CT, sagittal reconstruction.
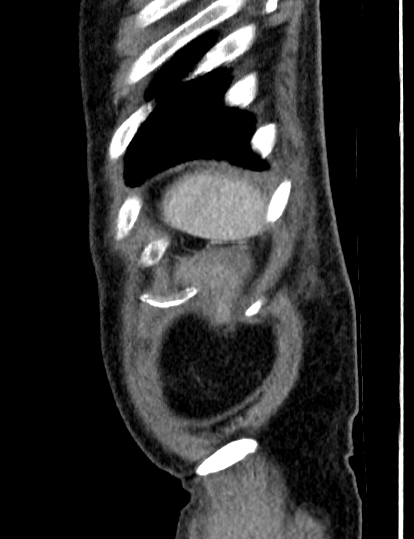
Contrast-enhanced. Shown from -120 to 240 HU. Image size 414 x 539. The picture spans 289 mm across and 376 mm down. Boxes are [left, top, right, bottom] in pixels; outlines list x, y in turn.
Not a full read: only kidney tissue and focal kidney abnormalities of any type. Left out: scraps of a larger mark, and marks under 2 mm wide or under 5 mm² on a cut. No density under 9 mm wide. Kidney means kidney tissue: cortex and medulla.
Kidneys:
On the left, this cut meets only the lesion; it joins the kidney tissue on other slices.
Lesion of the left kidney, 56 by 50 mm, outline [232, 250, 246, 250, 250, 252, 254, 256, 255, 268, 247, 274, 245, 283, 241, 286, 241, 289, 235, 302, 232, 317, 227, 323, 212, 324, 202, 311, 205, 304, 205, 301, 200, 297, 198, 288, 193, 283, 186, 282, 180, 278, 179, 264, 184, 258, 190, 255, 215, 254]; attenuation near 55 HU.